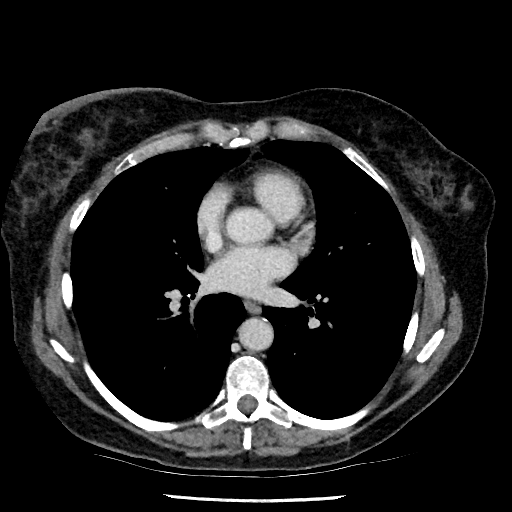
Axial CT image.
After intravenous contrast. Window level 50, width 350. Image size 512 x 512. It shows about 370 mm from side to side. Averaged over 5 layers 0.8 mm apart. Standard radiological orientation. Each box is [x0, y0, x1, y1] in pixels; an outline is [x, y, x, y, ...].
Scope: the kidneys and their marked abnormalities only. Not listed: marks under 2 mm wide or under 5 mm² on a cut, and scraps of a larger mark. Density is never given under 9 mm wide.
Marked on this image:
This slice is roughly 12 cm above the level of the kidneys and shows no kidney.